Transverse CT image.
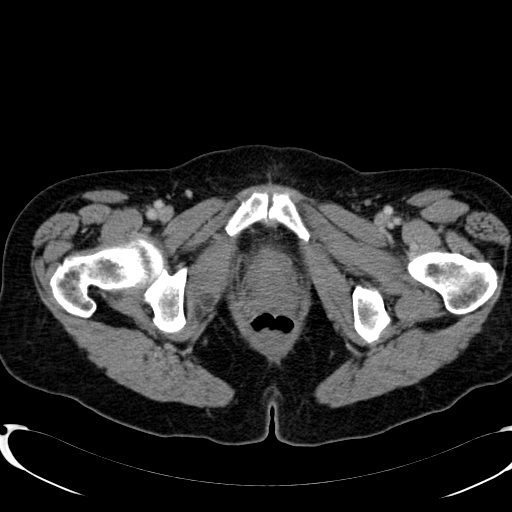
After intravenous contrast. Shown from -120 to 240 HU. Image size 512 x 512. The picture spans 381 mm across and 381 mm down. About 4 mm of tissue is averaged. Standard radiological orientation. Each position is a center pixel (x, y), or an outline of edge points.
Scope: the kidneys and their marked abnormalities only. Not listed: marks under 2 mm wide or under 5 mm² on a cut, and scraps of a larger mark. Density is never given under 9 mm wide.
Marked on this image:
The slice lies below the level of the kidneys, by roughly 18 cm; no kidney tissue is cut.